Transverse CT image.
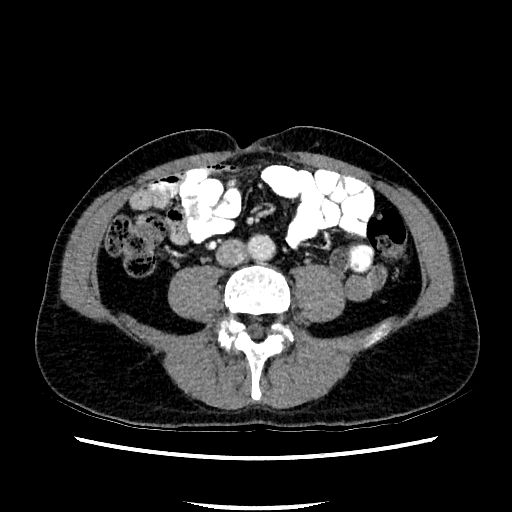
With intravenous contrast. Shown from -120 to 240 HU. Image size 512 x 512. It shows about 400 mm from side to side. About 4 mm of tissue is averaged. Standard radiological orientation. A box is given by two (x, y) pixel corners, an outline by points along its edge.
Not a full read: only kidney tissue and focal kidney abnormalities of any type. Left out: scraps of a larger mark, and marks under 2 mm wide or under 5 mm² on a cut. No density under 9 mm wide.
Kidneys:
The slice lies below the level of the kidneys, by roughly 4 cm; no kidney tissue is cut.